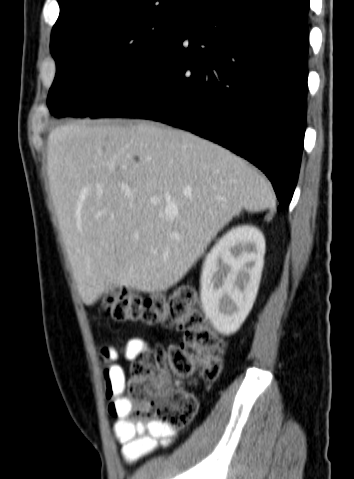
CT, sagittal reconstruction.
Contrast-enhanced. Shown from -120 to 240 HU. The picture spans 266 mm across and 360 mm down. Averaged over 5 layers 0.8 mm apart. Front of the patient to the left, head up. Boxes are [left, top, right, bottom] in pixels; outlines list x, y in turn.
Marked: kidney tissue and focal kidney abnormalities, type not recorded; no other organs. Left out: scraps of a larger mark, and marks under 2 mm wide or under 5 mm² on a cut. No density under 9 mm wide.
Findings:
The right renal parenchyma is at [199, 223, 267, 336].
No focal abnormality is marked in the right kidney on this image.